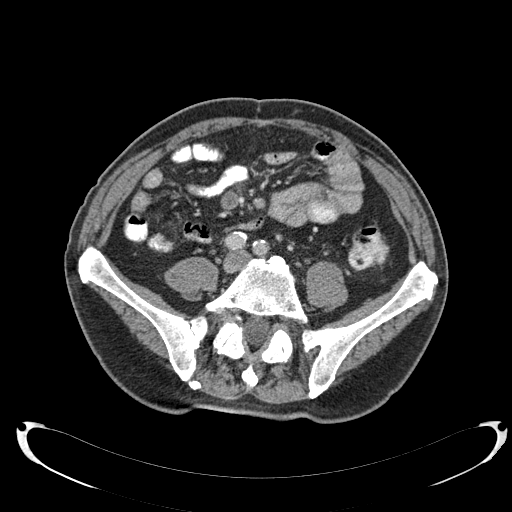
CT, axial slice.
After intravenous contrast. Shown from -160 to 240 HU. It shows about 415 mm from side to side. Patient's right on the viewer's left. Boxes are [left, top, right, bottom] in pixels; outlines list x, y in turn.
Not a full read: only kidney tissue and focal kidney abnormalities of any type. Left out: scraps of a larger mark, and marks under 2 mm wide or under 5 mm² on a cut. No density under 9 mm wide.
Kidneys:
No kidney is on this slice, which lies about 3 cm below the level of the kidneys.